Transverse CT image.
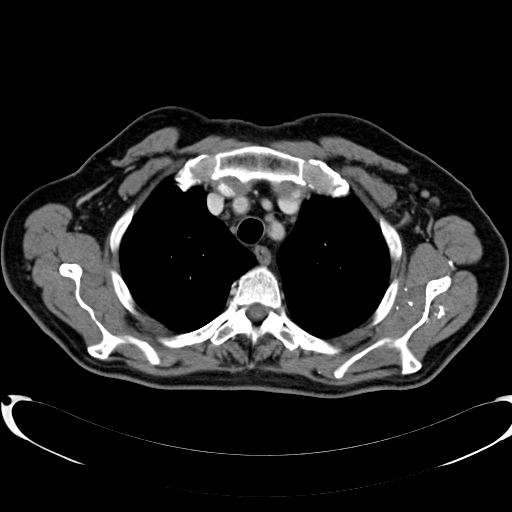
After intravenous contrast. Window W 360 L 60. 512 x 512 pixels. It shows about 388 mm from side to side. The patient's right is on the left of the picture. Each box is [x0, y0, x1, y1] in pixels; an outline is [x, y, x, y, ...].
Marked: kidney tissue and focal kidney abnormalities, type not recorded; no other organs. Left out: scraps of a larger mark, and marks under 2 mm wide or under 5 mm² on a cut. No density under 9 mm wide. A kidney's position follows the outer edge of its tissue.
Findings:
The slice lies above the level of the kidneys, by roughly 25 cm; no kidney tissue is cut.